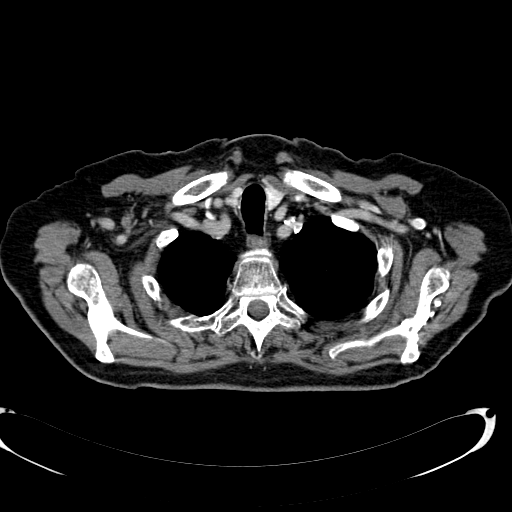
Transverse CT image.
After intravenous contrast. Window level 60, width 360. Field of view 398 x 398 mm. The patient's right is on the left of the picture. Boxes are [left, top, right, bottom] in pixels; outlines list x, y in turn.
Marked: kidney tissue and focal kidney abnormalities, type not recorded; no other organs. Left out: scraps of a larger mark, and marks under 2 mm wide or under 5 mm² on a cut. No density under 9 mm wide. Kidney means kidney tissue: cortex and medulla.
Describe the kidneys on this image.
This slice is about 23 cm above the level of the kidneys and shows no kidney.